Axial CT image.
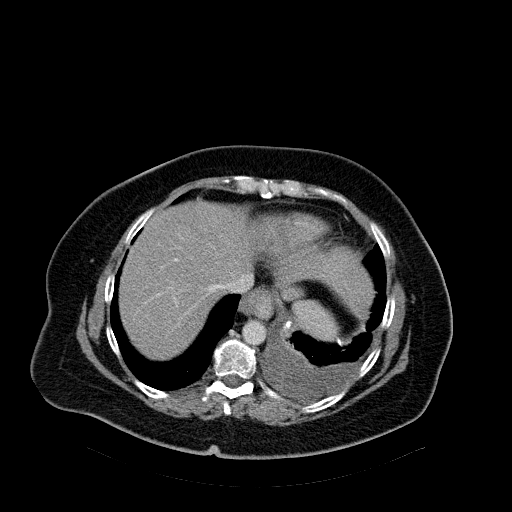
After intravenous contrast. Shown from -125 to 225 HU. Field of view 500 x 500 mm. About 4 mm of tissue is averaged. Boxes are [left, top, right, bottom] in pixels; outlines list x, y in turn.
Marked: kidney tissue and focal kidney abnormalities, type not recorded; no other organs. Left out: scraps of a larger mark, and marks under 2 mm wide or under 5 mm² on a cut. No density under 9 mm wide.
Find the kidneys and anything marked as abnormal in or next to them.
The slice lies above the level of the kidneys, by roughly 6 cm; no kidney tissue is cut.